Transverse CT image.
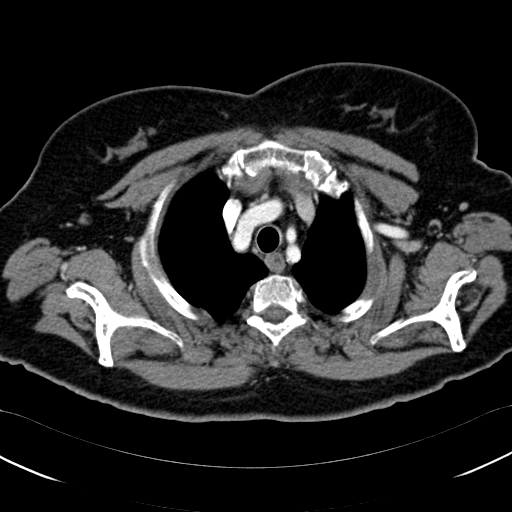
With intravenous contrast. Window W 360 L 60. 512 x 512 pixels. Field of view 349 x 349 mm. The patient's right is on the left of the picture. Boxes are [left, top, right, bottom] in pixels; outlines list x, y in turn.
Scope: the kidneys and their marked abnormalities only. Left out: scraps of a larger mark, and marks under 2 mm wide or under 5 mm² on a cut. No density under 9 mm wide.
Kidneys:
This slice is roughly 19 cm above the level of the kidneys and shows no kidney.